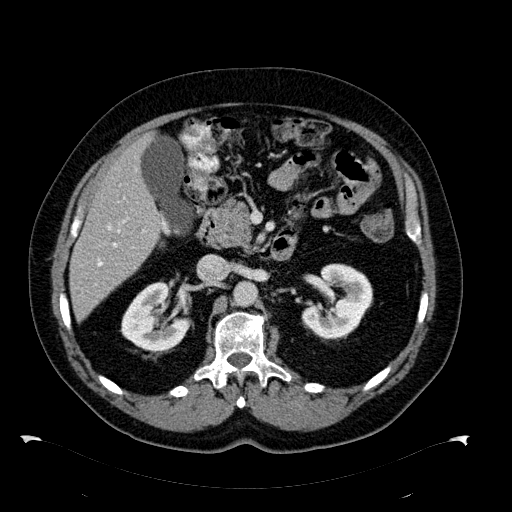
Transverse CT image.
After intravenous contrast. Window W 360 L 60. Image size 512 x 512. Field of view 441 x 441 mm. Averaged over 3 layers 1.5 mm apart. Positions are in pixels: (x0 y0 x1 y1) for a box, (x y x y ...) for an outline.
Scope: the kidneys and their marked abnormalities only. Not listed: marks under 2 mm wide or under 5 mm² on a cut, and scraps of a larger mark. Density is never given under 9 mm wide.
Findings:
Right kidney (120 280 191 354), cut through its middle third. Left kidney (300 262 375 340), at the level of its middle third.
No lesion is recorded in either kidney on this cut.